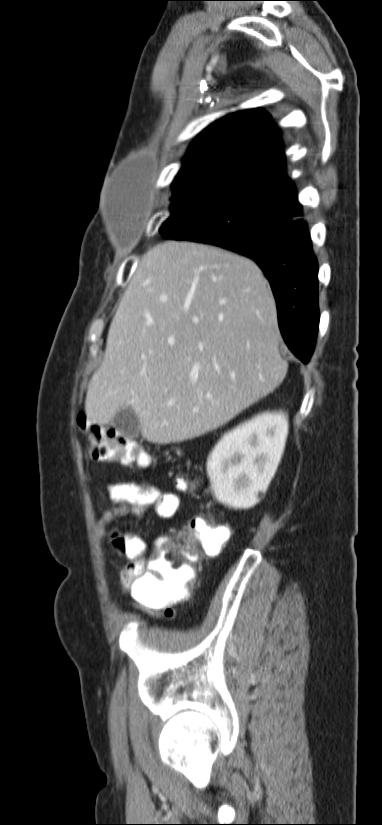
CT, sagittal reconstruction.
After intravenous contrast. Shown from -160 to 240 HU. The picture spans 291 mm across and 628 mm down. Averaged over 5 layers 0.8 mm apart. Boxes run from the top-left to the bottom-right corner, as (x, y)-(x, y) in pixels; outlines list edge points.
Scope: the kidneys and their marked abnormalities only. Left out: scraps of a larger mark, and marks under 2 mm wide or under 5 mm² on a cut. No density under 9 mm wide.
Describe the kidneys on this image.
The right renal parenchyma is at (206, 410)-(290, 511).
Focal abnormality of the right kidney, posterior lower pole, 9 x 7 mm, at (255, 489)-(267, 502).